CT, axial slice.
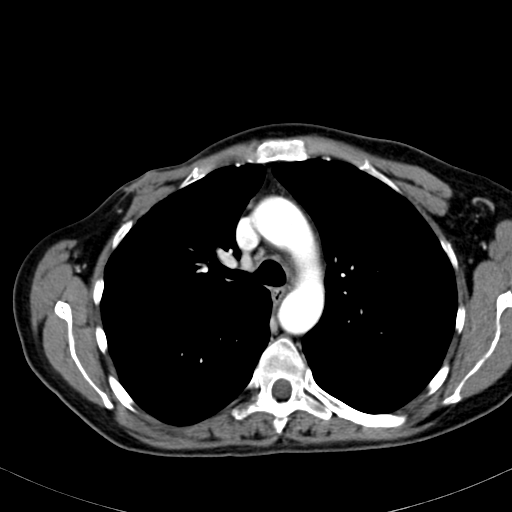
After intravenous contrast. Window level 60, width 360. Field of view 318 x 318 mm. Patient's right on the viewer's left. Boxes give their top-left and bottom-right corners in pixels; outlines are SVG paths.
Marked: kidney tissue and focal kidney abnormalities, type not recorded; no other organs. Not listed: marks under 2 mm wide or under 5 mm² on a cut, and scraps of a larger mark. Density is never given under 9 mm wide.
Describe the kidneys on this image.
The slice lies above the level of the kidneys, by roughly 17 cm; no kidney tissue is cut.